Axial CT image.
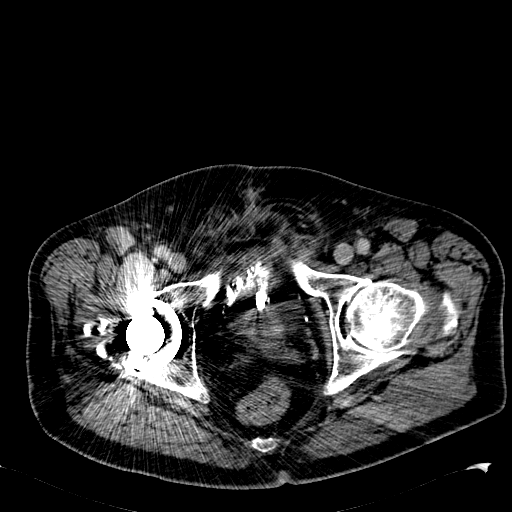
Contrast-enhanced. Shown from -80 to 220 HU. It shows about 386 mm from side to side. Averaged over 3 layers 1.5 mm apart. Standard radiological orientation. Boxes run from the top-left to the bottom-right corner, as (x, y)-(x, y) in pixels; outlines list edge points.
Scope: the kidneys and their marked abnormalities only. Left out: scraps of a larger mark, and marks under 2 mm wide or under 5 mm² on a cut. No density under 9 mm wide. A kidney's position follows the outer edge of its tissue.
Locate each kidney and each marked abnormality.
The slice lies below the level of the kidney, by about 15 cm; no kidney tissue is cut.